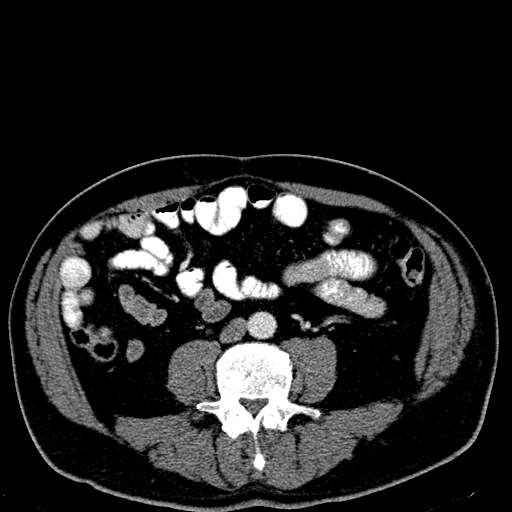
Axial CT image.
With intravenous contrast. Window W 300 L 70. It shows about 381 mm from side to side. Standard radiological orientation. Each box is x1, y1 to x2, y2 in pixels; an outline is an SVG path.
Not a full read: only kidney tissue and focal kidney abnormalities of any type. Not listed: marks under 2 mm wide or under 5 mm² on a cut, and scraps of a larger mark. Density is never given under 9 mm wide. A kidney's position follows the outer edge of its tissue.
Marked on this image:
No kidney is on this slice, which lies about 3 cm below the level of the kidneys.